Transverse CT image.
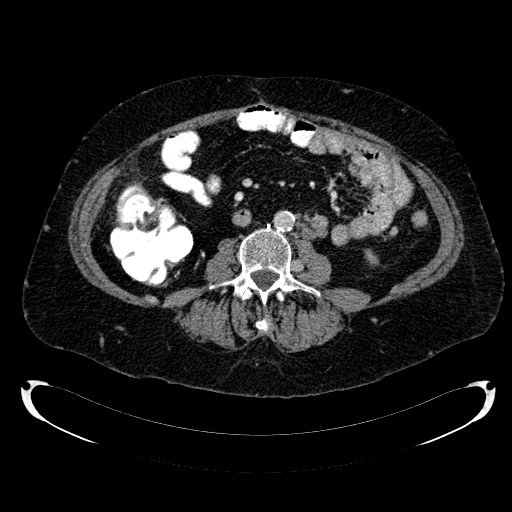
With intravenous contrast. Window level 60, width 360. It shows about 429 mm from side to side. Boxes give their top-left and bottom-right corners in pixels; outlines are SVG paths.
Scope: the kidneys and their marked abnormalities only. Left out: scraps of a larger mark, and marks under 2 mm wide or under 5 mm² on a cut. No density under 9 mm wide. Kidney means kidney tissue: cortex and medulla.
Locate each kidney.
The right kidney is not seen on this cut. Left kidney tissue: outline M365 248H371L380 257L381 260L380 266L371 267L366 263L364 258V249Z, at the level of its lower pole.
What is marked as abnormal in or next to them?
The left kidney shows no marked focal lesion here.